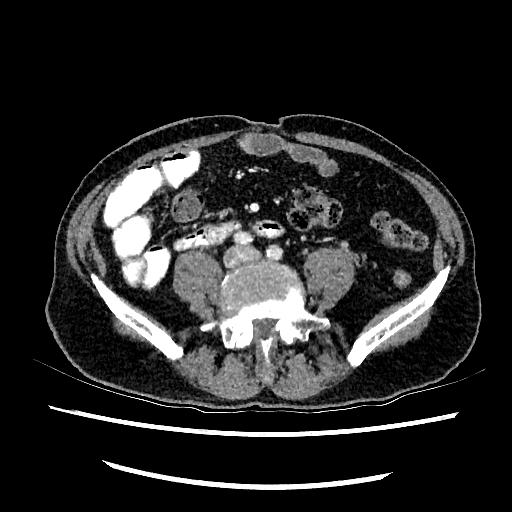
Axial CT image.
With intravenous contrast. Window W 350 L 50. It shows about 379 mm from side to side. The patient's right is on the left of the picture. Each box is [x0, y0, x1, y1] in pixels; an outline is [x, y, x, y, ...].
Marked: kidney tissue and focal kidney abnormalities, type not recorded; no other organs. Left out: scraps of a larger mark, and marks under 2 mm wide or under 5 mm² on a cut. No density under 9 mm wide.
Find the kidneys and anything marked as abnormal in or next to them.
The slice lies below the level of the kidneys, by roughly 5 cm; no kidney tissue is cut.